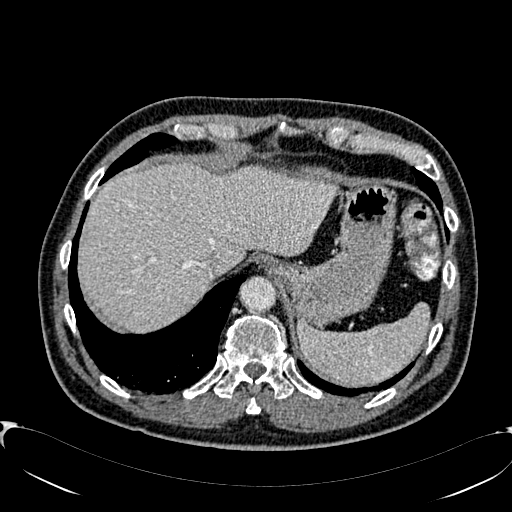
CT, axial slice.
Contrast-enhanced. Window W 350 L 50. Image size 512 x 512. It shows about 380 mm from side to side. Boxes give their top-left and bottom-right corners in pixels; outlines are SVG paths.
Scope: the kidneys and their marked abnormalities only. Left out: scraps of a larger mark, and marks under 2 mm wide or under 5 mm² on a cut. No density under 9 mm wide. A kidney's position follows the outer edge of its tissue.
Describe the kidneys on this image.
The slice lies above the level of the kidney, by about 3 cm; no kidney tissue is cut.